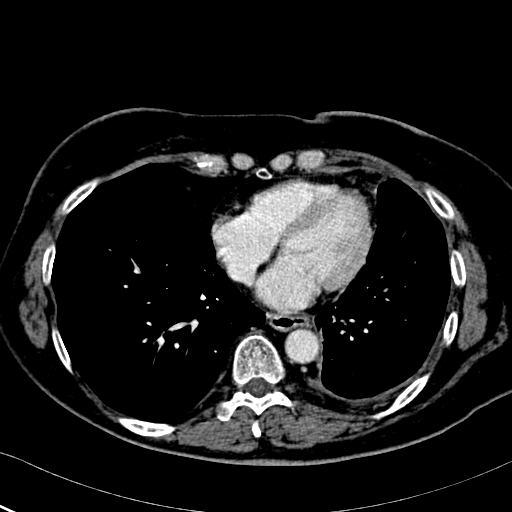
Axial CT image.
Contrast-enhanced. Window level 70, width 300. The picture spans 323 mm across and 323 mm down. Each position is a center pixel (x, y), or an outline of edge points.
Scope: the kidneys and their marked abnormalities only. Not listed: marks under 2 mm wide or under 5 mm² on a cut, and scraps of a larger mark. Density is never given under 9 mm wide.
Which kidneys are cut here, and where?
No kidney is on this slice, which lies roughly 9 cm above the level of the kidneys.
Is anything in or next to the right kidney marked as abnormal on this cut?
No.
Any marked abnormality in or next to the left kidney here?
No.